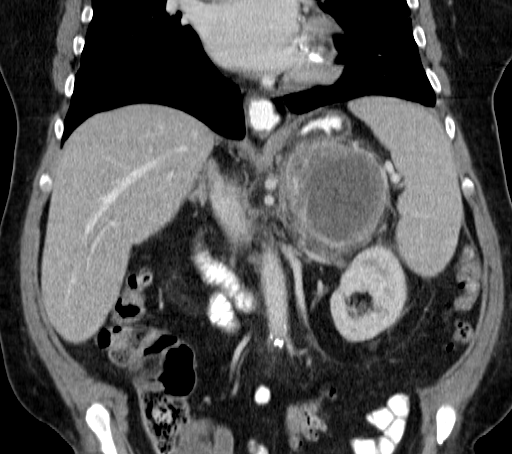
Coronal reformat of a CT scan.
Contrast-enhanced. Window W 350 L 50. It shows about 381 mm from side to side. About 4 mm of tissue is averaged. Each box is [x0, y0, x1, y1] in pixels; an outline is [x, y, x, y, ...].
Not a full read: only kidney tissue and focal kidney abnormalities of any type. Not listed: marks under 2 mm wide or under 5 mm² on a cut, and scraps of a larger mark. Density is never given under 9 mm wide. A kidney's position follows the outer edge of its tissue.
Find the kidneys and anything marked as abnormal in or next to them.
The right kidney is not seen on this cut. Left kidney tissue: outline [372, 247, 383, 248, 391, 252, 395, 256, 404, 273, 406, 280, 407, 298, 402, 312, 390, 328, 370, 341, 351, 342, 346, 340, 336, 328, 330, 308, 331, 296, 339, 286, 342, 276, 351, 265, 356, 256, 367, 248].
- Mass next to the left kidney, 90 mm, outline [315, 142, 335, 142, 358, 147, 375, 156, 382, 173, 385, 184, 381, 216, 370, 240, 360, 248, 357, 248, 353, 254, 348, 254, 346, 256, 327, 256, 324, 254, 319, 254, 320, 241, 300, 231, 297, 216, 293, 211, 288, 200, 287, 196, 290, 194, 287, 190, 288, 181, 286, 160, 298, 145]; more likely adrenal than renal; attenuation near 35 HU, hypodense to the adjacent parenchyma (110 HU).